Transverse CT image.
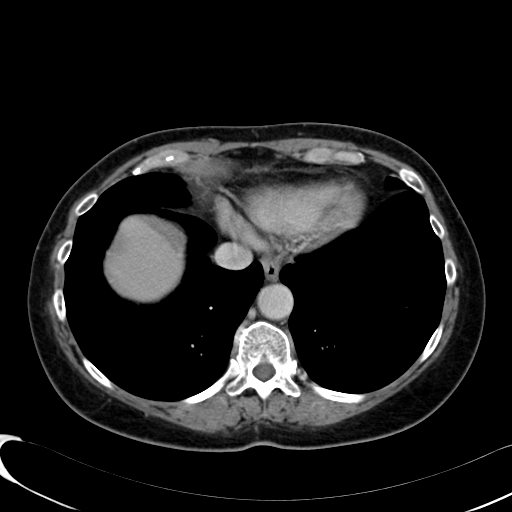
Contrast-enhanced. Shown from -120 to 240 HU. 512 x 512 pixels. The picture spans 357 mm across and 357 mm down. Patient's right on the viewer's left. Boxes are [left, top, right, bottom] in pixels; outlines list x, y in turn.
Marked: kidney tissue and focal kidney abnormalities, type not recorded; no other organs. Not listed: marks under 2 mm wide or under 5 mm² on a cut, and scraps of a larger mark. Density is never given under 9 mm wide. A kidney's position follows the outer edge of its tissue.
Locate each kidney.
This slice is about 5 cm above the level of the kidneys and shows no kidney.
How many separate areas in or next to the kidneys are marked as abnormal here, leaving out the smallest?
None.